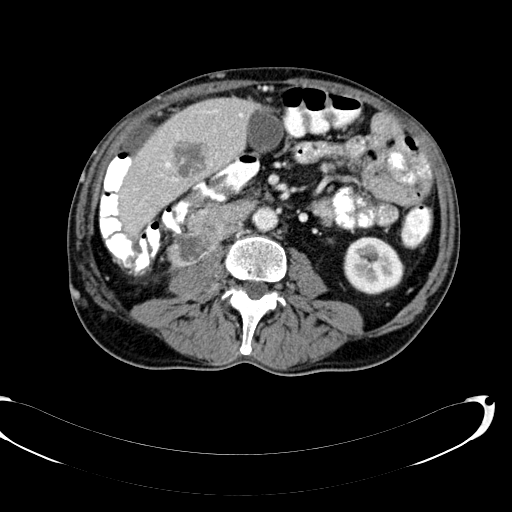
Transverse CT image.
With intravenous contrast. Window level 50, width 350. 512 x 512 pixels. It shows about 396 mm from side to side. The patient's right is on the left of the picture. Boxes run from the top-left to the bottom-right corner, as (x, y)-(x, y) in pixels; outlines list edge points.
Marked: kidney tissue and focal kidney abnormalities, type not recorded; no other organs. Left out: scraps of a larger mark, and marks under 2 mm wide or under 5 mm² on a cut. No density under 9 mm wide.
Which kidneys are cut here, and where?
The right kidney is not seen on this cut. Left kidney tissue: (342, 236)-(405, 295), at the level of its lower pole.
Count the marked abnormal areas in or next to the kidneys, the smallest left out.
None.
No focal abnormality is marked in the left kidney on this image.